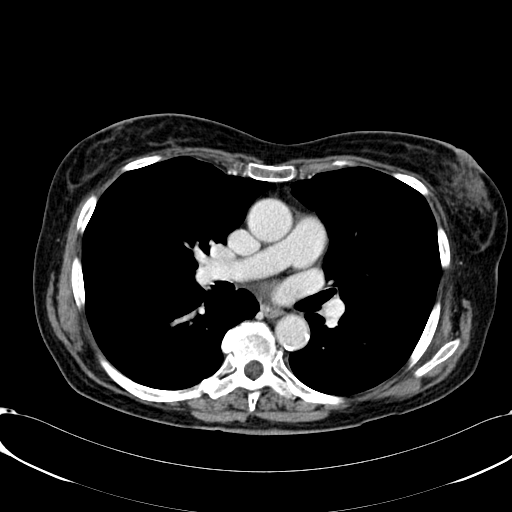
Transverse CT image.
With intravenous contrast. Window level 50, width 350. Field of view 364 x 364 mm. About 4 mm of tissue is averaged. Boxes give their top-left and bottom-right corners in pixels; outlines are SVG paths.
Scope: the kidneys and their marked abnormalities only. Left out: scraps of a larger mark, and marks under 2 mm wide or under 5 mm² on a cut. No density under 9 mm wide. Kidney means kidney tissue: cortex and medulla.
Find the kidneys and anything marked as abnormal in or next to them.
No kidney is on this slice, which lies roughly 16 cm above the level of the kidneys.